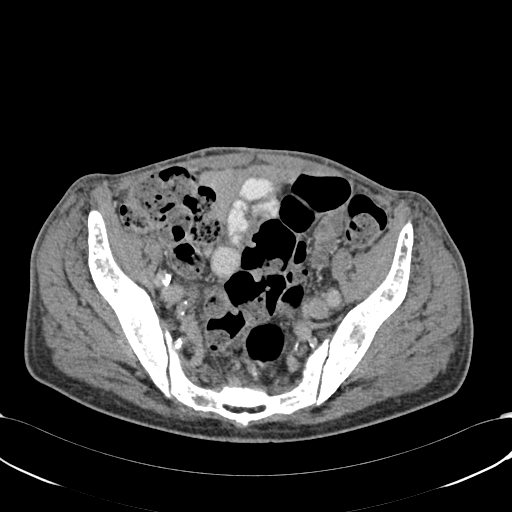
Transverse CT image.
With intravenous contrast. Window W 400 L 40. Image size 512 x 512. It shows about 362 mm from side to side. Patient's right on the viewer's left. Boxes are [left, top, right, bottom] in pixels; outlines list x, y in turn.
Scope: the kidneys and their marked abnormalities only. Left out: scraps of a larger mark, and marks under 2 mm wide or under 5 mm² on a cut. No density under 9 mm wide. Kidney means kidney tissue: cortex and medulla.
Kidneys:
This slice is about 9 cm below the level of the kidneys and shows no kidney.